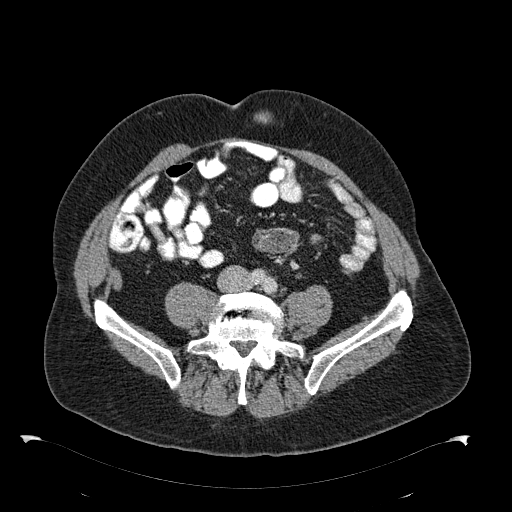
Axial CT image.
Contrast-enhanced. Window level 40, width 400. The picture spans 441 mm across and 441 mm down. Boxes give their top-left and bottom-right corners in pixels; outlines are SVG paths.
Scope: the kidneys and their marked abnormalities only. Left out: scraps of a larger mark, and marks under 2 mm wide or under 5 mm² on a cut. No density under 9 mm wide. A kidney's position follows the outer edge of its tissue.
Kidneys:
This slice is about 6 cm below the level of the kidneys and shows no kidney.